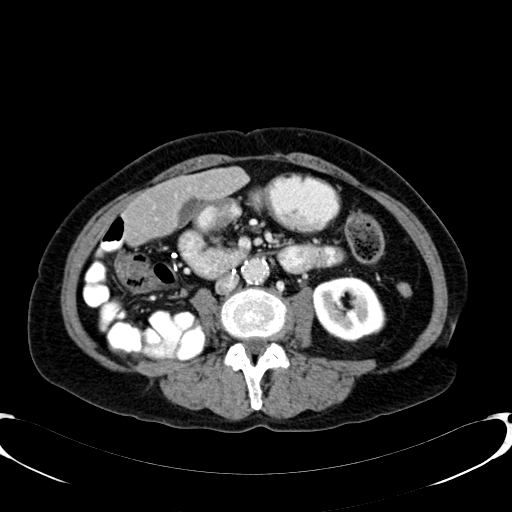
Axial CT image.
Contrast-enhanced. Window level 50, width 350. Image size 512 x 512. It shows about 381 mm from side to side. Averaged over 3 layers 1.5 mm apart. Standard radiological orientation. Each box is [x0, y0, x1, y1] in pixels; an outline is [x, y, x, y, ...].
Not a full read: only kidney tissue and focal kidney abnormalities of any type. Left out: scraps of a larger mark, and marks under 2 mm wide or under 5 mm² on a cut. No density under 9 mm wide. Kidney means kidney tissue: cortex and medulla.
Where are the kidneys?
The right renal fossa holds no kidney. Left kidney tissue: outline [340, 278, 357, 278, 361, 281, 366, 282, 374, 290, 375, 295, 378, 298, 380, 305, 382, 306, 384, 314, 383, 325, 379, 331, 372, 333, 371, 335, 361, 337, 357, 340, 345, 340, 333, 335, 321, 324, 320, 319, 317, 316, 316, 307, 314, 306, 314, 290, 318, 285, 333, 280, 339, 280], cut through its lower third.
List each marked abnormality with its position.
No focal abnormality is recorded in the left kidney on this cut.